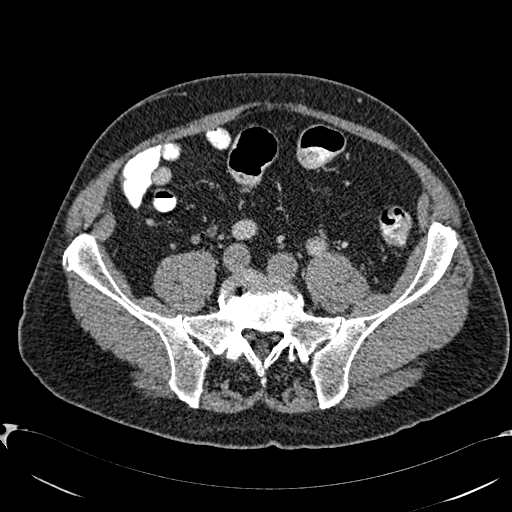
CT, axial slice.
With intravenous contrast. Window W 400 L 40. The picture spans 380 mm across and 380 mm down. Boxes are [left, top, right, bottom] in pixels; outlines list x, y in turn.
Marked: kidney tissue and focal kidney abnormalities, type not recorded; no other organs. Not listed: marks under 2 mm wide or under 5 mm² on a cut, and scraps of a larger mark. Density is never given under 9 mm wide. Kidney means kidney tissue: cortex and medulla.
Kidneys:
This slice is roughly 7 cm below the level of the kidney and shows no kidney.